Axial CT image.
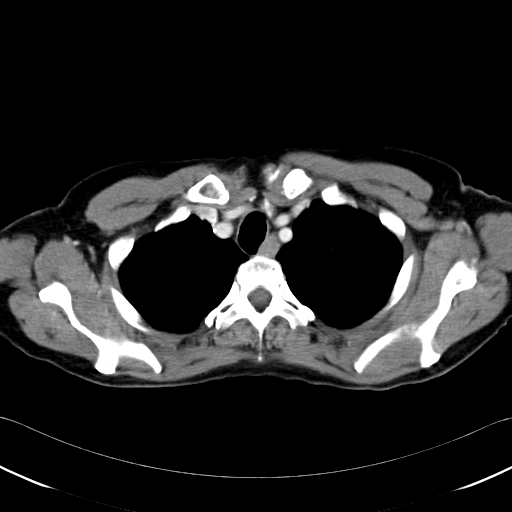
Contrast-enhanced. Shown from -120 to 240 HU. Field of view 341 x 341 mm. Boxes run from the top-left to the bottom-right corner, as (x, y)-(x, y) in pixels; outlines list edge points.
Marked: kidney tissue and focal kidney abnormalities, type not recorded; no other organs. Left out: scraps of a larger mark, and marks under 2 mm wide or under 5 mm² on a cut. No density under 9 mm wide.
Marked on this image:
No kidney is on this slice, which lies roughly 20 cm above the level of the kidneys.